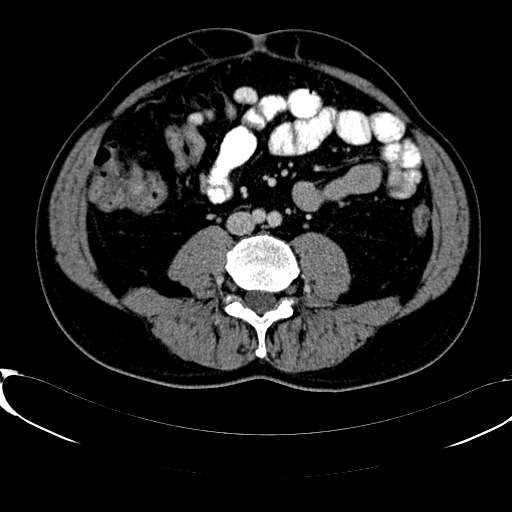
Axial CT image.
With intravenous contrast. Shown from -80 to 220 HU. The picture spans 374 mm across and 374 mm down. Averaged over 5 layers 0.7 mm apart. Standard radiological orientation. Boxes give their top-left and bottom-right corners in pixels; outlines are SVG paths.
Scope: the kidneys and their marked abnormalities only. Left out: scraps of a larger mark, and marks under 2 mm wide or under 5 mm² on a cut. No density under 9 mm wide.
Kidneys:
This slice is less than 3 cm below the level of the kidneys and shows no kidney.